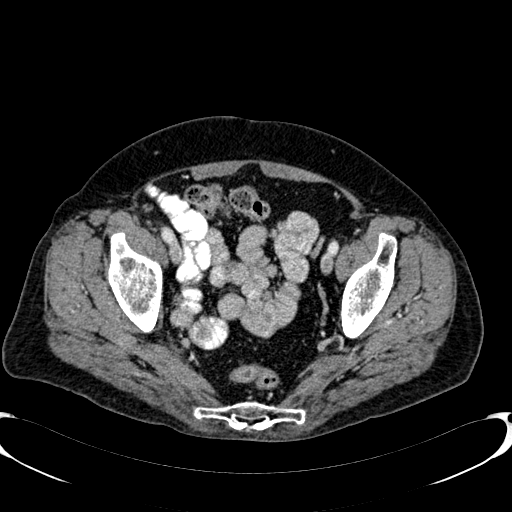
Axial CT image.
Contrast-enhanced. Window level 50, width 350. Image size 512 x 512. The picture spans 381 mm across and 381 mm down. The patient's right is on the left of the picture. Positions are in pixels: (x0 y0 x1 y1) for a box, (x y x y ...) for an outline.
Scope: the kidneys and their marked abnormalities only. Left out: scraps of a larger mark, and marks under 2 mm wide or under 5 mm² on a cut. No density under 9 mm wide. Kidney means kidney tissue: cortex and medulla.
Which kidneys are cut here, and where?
This slice is about 9 cm below the level of the kidney and shows no kidney.
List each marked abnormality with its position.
None.